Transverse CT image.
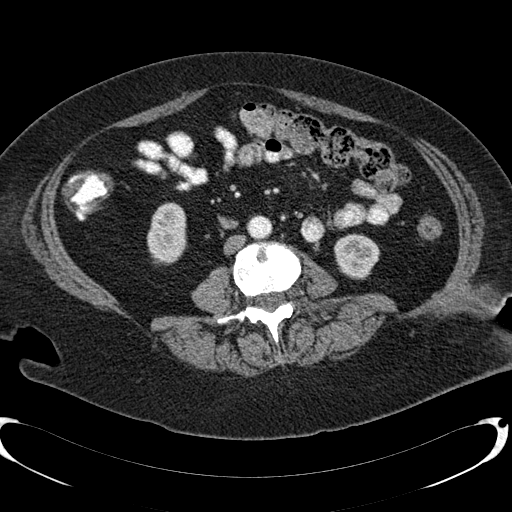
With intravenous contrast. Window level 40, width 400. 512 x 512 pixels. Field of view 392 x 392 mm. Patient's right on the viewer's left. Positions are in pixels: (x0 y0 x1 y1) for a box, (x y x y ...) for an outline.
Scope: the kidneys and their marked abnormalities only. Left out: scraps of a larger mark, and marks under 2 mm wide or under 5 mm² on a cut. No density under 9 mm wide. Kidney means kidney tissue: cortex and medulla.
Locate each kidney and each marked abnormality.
Right kidney (145 202 188 266). Left kidney tissue: (333 232 381 280), at the level of its lower pole.
No lesion is recorded in either kidney on this cut.